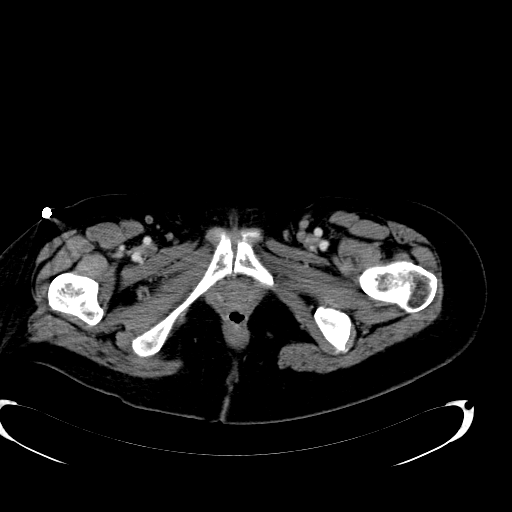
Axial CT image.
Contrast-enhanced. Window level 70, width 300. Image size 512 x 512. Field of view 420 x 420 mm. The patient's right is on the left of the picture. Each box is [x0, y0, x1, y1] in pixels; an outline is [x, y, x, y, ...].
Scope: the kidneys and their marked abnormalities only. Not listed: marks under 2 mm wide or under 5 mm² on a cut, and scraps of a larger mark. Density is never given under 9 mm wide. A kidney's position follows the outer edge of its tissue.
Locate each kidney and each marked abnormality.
No kidney is on this slice, which lies about 22 cm below the level of the kidneys.